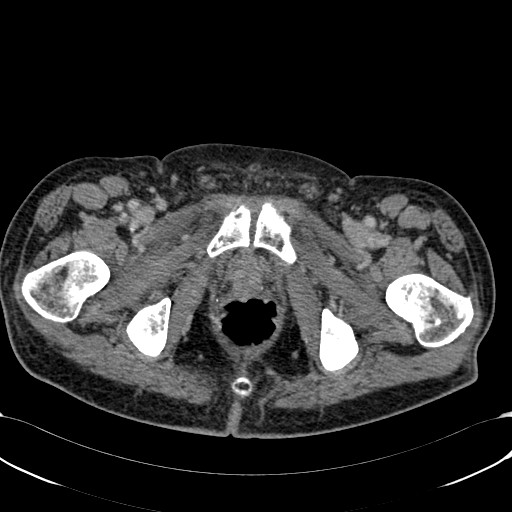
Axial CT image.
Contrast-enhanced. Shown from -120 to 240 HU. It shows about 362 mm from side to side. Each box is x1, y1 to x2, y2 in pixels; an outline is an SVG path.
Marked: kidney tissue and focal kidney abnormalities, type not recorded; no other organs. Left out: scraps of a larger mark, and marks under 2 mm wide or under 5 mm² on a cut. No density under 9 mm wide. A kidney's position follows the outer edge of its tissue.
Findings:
This slice is about 19 cm below the level of the kidneys and shows no kidney.